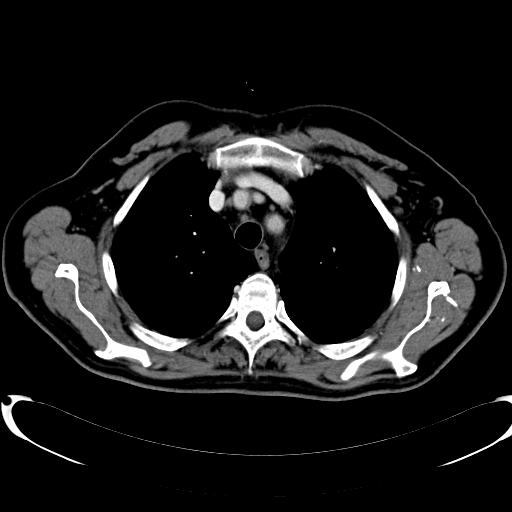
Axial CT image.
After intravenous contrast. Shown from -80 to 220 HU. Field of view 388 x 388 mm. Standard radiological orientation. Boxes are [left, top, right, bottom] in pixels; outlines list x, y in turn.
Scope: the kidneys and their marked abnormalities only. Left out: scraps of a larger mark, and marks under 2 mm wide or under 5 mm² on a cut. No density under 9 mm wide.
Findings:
The slice lies above the level of the kidneys, by about 24 cm; no kidney tissue is cut.